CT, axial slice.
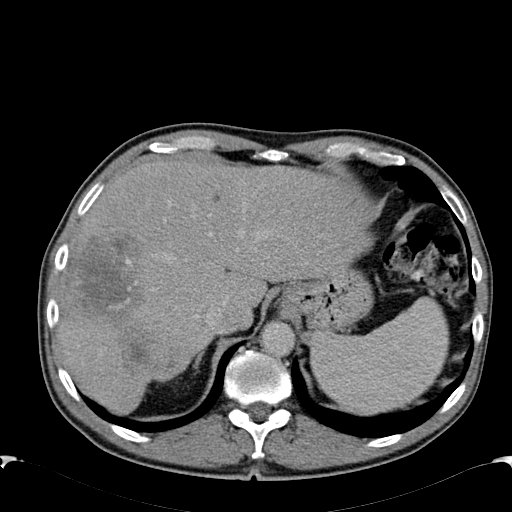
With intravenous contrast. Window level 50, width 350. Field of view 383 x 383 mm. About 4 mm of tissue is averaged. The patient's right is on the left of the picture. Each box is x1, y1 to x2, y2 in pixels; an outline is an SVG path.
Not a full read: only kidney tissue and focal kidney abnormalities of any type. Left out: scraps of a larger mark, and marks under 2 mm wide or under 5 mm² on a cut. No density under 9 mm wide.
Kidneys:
This slice is less than 3 cm above the level of the kidneys and shows no kidney.